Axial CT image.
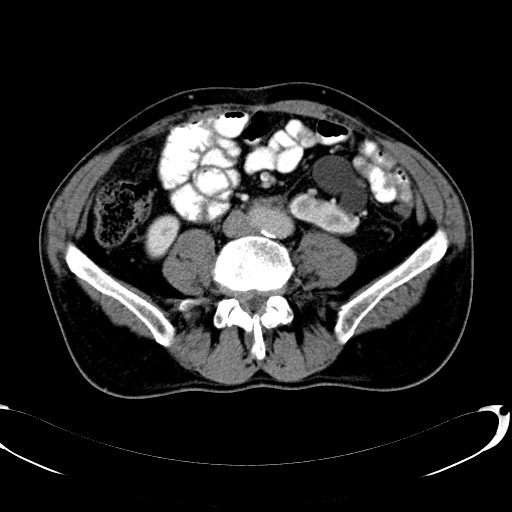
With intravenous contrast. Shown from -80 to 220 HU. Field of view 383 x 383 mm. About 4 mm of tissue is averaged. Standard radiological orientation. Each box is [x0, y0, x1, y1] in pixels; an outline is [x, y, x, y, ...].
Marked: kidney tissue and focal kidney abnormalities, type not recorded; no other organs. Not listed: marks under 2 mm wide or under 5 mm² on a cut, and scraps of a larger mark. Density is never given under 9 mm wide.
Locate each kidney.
Right kidney tissue: outline [163, 215, 172, 215, 173, 217, 178, 219, 179, 221, 178, 234, 176, 235, 171, 246, 168, 248, 167, 253, 163, 257, 152, 258, 148, 254, 146, 247, 147, 231, 150, 228, 152, 222, 155, 219, 162, 217]; the slice crosses its lower pole. Left kidney tissue: outline [303, 194, 309, 194, 316, 199, 324, 200, 326, 202, 333, 202, 339, 206, 346, 206, 343, 208, 352, 211, 352, 213, 355, 216, 359, 217, 359, 226, 351, 234, 338, 235, 325, 233, 314, 226, 307, 224, 306, 222, 298, 220, 288, 212, 288, 206, 293, 198].
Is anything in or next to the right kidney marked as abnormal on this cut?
None to list on this cut.
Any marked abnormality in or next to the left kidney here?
No. No focal abnormality is marked in the left kidney on this image.